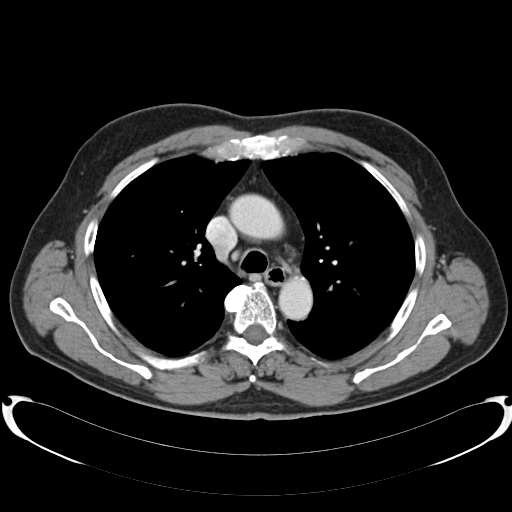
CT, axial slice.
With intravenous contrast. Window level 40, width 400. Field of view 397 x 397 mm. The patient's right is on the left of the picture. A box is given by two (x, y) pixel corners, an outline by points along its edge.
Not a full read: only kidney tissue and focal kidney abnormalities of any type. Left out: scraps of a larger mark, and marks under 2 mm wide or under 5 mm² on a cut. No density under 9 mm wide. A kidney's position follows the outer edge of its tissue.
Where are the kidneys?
The slice lies above the level of the kidneys, by about 19 cm; no kidney tissue is cut.
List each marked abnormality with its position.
None.